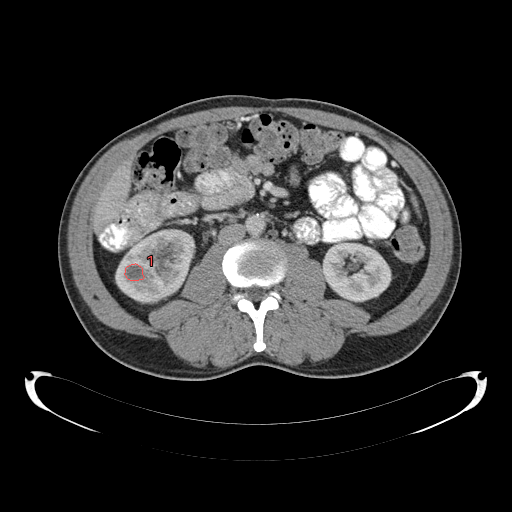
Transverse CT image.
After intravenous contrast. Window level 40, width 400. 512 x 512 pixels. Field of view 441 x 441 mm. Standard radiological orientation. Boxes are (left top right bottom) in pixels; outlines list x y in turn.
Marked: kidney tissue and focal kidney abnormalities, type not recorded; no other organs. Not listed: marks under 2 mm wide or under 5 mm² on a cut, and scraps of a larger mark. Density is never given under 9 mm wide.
Right kidney tissue: outline (168 229 185 231 190 236 192 236 194 240 194 254 192 261 190 262 185 280 183 281 181 287 175 293 168 296 164 300 161 300 156 303 142 303 136 301 134 298 131 298 125 294 116 284 115 280 117 268 120 265 125 254 138 241 152 235 153 233). Left kidney tissue: outline (341 243 358 243 366 245 374 248 382 255 382 257 390 267 391 282 389 287 380 296 371 298 370 300 363 302 349 301 340 296 327 283 324 274 325 255 332 246).
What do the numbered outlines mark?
1. The right kidney has a focal abnormality of 16 by 12 mm, lateral part, about 20 HU inside, near water density, darker than the nearby kidney tissue (about 110 HU).